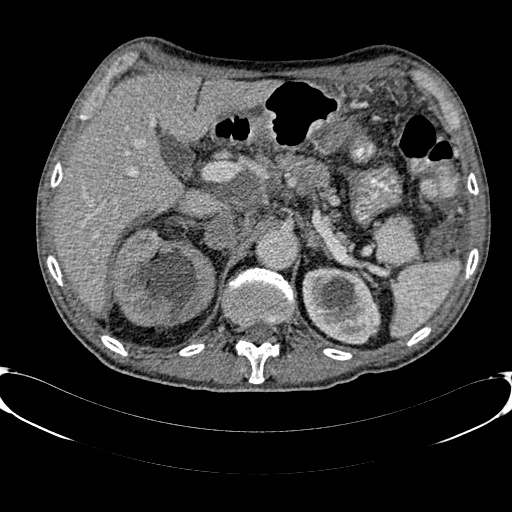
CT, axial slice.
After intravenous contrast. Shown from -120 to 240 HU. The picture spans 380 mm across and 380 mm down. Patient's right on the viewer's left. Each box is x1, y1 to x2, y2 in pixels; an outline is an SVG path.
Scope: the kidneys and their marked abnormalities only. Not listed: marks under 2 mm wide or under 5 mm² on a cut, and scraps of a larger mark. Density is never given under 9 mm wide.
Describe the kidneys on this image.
Right kidney tissue: outline M140 228L155 229L158 232L160 239L162 240V245L160 246L158 251L155 253V255L151 258L146 267H144L143 271L141 272V275L146 280L147 294L153 298L160 301L180 302L190 297L196 289V274L191 263L180 253L177 245L179 241H189L193 246L204 253L211 261L214 271V291L208 301V305L200 315L183 325H175L170 327H145L137 325L133 319L131 317H128L125 314V312L121 309L120 304L116 300L115 292L109 286L110 264L115 259L116 253L119 251L124 241L132 233H134L137 229Z. Left kidney tissue: outline M320 266H332L341 268L342 270L354 272L362 277L373 293L377 316L379 311V329L378 326L376 337V334H374V330L373 337L371 330L368 339L364 343L347 344L336 341L333 338L322 333L311 321L304 303L303 284L306 276L311 272V270L318 269Z; the slice crosses its upper pole.
[{"finding": "focal lesion", "kidney": "left", "site": "anterior part", "size": "29 x 24 mm", "density": "attenuation near 5 HU, near water density", "location": "x1=318 y1=274 x2=356 y2=311"}]
No focal abnormality is marked in the right kidney on this image.